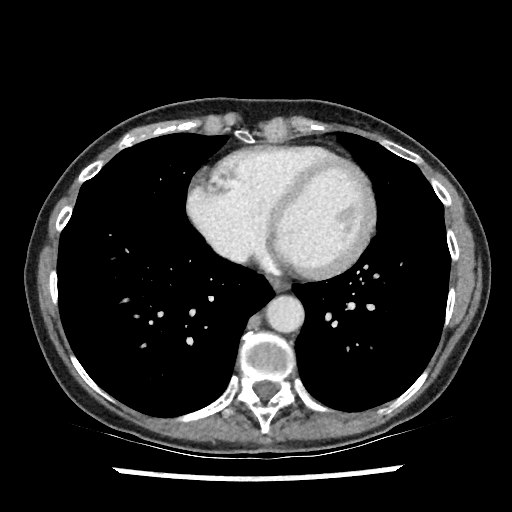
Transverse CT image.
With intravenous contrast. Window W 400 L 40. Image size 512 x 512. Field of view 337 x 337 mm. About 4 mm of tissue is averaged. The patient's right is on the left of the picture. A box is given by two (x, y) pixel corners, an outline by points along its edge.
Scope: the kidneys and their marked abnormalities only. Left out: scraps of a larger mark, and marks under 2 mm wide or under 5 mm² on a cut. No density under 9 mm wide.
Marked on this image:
This slice is roughly 7 cm above the level of the kidneys and shows no kidney.